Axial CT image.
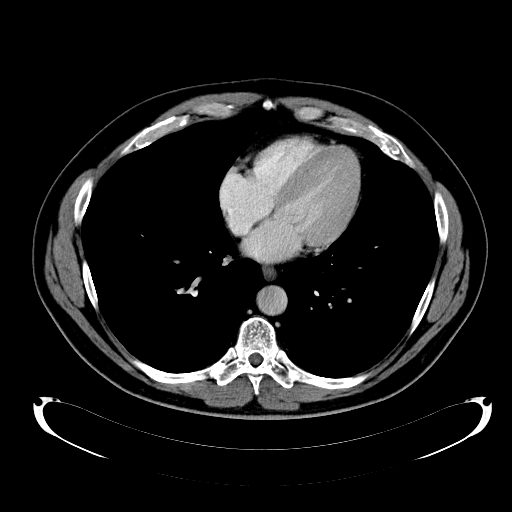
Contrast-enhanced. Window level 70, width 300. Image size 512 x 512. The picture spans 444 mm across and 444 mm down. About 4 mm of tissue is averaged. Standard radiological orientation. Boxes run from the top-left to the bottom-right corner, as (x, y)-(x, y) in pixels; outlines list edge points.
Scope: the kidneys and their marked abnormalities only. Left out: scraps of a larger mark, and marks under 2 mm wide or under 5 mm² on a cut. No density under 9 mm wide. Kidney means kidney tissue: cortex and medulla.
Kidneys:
No kidney is on this slice, which lies about 11 cm above the level of the kidneys.